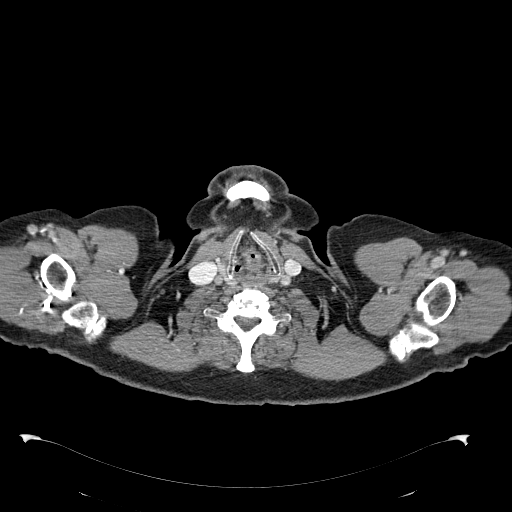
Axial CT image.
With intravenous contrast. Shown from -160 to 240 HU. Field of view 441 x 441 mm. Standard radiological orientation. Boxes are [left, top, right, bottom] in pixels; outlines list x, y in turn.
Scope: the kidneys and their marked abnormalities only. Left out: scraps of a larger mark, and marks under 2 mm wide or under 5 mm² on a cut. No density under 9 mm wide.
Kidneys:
This slice is roughly 27 cm above the level of the kidneys and shows no kidney.